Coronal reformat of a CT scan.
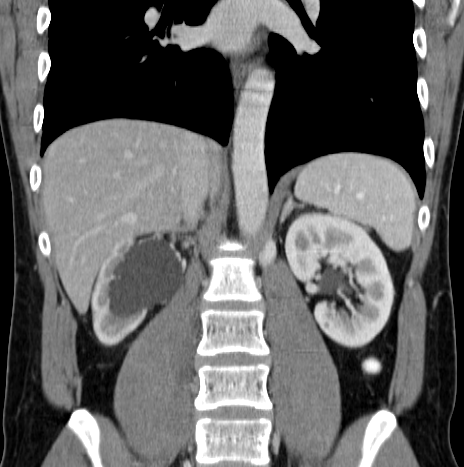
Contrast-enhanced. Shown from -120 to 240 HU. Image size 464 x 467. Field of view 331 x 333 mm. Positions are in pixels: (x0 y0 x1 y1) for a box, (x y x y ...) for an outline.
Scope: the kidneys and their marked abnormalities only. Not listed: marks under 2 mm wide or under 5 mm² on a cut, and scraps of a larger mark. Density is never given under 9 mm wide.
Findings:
The right renal parenchyma is at (89 237 149 348). Left kidney tissue: (283 212 396 350).
No focal abnormality is recorded in either kidney on this cut.